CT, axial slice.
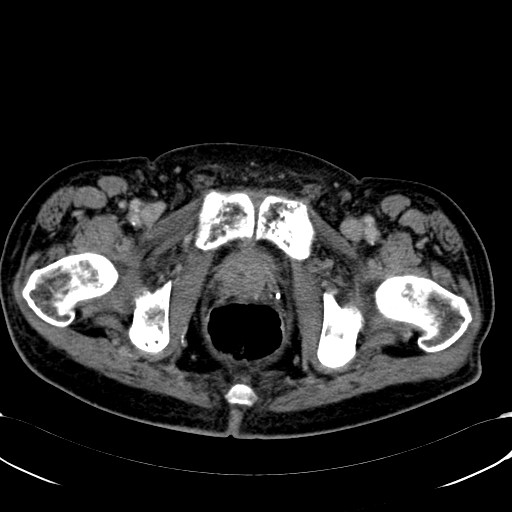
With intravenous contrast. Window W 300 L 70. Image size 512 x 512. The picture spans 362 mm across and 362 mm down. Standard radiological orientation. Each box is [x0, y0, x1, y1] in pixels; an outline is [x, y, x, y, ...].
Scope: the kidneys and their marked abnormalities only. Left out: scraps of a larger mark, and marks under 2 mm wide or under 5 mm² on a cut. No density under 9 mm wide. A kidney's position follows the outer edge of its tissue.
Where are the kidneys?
No kidney is on this slice, which lies about 18 cm below the level of the kidneys.
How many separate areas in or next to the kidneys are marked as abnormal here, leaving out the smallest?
None.